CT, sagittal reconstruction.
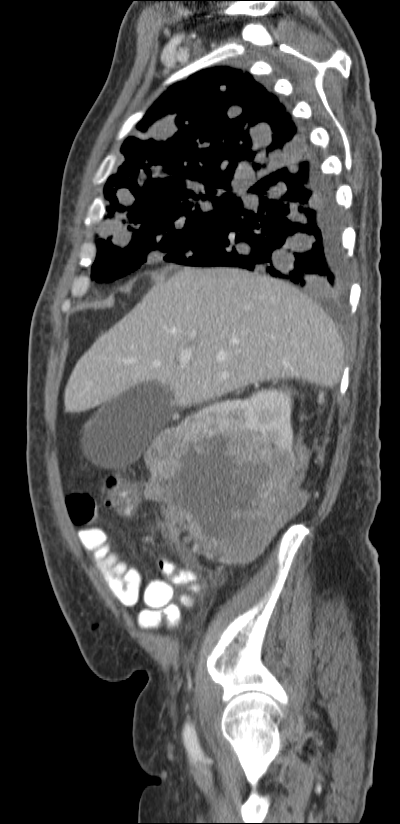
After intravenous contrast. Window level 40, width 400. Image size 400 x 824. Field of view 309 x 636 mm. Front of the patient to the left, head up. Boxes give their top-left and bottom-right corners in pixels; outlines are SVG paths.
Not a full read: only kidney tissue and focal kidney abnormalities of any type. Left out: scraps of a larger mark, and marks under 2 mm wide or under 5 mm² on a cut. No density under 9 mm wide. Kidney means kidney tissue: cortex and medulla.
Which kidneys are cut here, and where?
Right kidney tissue: outline M264 389H287L292 395V407L290 417L294 437L293 443L295 445V448L292 451L275 449V445L271 443L270 439L267 438L261 430L246 428L248 424L246 420L249 417L247 414L242 412L212 410L219 403L236 399H244L255 392Z.
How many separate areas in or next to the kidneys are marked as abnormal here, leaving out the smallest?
One.
132 x 117 mm lesion of the right kidney, outline M206 410H229L249 414L250 415L247 421L249 425L245 426L256 430H263L266 436L271 439V442L275 443L276 449L291 451L296 444H301L304 448L309 450V453L311 455L309 463L305 467L303 480L297 486L298 488L304 490L311 496L310 501L294 518L283 525L282 528L272 538L270 542L271 544L264 548L265 550L263 553L260 554L254 561L248 564H224L217 560H220V558H217L210 554H192L205 551L199 550V548L195 546L193 543H186L181 548H172L168 545L169 542L161 534L164 530L161 528V525L163 524V519L165 518V516L162 513L163 509L160 507L161 503L156 502L154 500H150L145 497L146 487L150 483V479L154 477V474L145 461V455L154 438L159 433L160 430L179 426L182 421L191 414Z; average density 40 HU, darker than the nearby kidney tissue (about 105 HU).